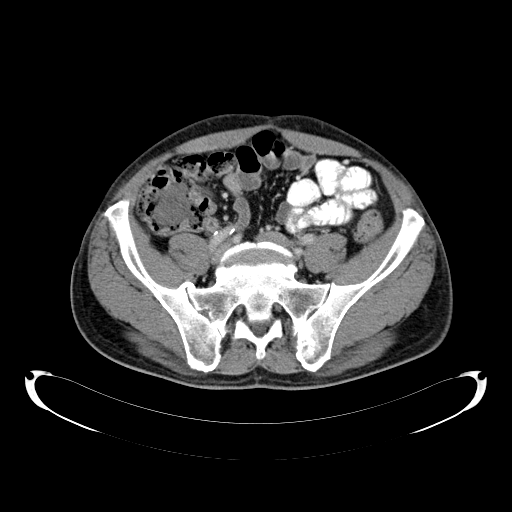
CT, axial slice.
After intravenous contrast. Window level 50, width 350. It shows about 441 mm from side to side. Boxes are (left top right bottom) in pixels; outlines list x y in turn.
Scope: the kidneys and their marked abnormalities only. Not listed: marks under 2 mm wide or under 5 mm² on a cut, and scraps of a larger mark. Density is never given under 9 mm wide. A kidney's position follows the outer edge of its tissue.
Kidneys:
No kidney is on this slice, which lies about 6 cm below the level of the kidneys.